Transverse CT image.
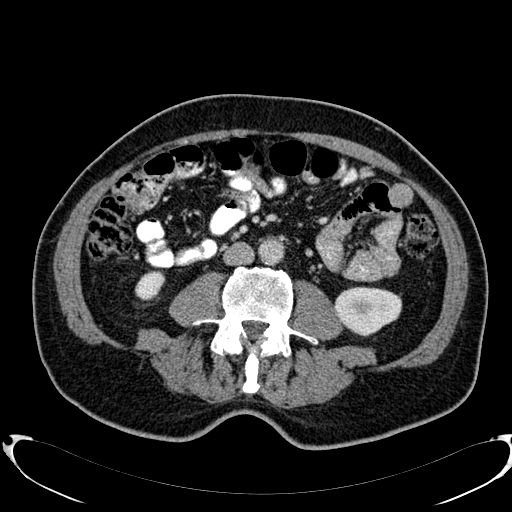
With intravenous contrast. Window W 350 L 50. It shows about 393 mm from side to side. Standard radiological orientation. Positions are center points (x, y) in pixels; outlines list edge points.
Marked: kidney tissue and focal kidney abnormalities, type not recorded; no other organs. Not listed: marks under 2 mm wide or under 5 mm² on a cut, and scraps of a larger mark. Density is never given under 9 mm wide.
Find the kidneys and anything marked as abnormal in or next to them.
Right kidney tissue: outline (151, 272) (160, 272) (164, 276) (164, 283) (162, 288) (160, 289) (160, 291) (154, 298) (152, 298) (151, 300) (142, 300) (141, 298) (138, 297) (137, 285) (143, 276) (148, 275), cut through its lower pole. Left kidney tissue: outline (353, 288) (374, 288) (396, 294) (401, 300) (401, 311) (399, 317) (393, 322) (385, 324) (377, 332) (371, 335) (360, 335) (350, 330) (337, 313) (336, 300) (341, 293), at the level of its lower pole.
No abnormality is recorded in either kidney on this cut.